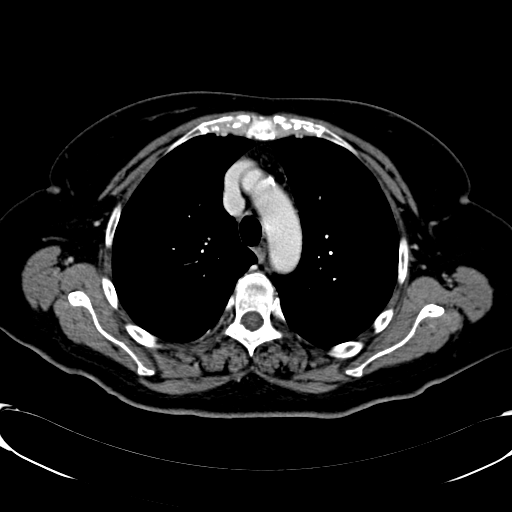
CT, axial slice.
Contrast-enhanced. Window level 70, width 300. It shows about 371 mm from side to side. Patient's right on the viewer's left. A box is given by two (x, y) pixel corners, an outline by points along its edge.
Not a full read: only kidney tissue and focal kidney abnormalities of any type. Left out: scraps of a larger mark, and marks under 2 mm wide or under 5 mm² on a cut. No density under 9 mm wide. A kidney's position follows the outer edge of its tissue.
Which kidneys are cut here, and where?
This slice is about 17 cm above the level of the kidneys and shows no kidney.
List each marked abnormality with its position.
None.